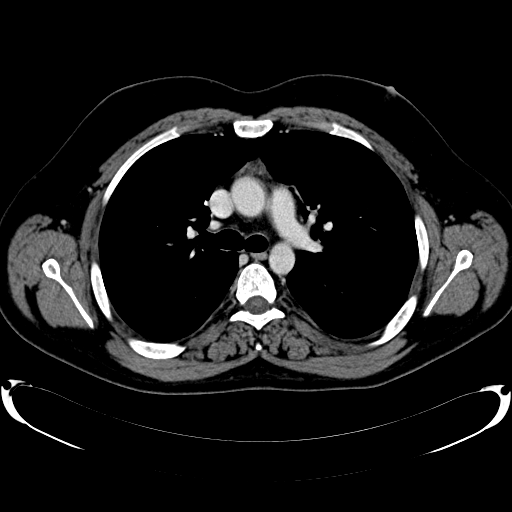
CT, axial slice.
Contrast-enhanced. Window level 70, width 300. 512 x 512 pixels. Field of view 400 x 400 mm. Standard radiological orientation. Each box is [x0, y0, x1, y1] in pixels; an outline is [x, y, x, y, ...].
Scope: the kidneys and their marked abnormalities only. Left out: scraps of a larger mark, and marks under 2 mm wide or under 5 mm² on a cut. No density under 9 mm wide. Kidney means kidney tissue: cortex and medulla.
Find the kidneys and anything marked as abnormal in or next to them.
The slice lies above the level of the kidneys, by about 19 cm; no kidney tissue is cut.